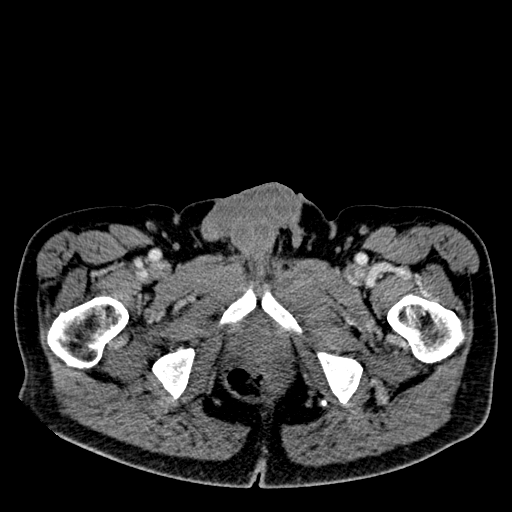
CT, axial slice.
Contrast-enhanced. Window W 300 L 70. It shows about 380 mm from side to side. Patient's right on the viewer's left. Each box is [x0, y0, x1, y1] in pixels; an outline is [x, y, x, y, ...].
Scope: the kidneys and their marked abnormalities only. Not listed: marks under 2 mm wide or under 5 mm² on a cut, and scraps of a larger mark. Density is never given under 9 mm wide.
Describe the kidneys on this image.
The slice lies below the level of the kidney, by roughly 20 cm; no kidney tissue is cut.